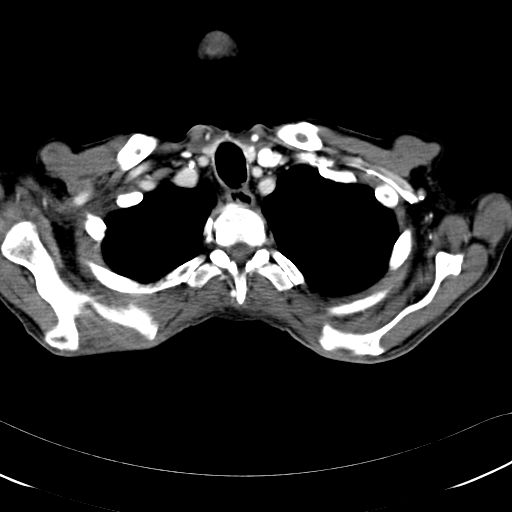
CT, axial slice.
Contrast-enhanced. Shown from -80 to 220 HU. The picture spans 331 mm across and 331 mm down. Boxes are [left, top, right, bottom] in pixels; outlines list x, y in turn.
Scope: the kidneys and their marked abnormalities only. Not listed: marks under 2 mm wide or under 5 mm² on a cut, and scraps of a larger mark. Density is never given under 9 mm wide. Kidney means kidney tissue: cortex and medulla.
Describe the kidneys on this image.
This slice is roughly 21 cm above the level of the kidneys and shows no kidney.